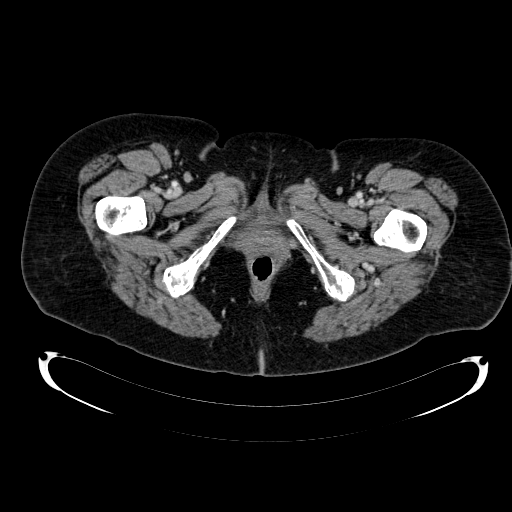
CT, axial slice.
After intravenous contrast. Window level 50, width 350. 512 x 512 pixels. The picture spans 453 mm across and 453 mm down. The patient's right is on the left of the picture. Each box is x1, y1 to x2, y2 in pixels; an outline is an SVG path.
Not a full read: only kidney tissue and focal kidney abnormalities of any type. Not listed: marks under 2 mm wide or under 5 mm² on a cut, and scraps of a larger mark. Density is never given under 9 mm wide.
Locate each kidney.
The slice lies below the level of the kidneys, by roughly 21 cm; no kidney tissue is cut.
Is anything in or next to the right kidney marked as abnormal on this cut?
No.
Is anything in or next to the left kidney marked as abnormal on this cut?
No.